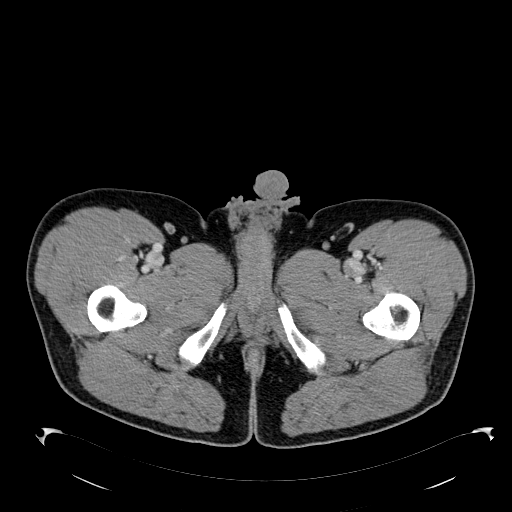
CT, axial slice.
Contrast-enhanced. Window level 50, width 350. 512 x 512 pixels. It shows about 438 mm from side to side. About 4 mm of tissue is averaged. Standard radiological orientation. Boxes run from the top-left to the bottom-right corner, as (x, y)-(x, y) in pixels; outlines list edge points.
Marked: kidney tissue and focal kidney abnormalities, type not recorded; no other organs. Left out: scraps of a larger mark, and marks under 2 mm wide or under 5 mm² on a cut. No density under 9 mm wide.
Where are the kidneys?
This slice is about 23 cm below the level of the kidneys and shows no kidney.
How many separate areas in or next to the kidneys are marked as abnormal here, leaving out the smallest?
None.